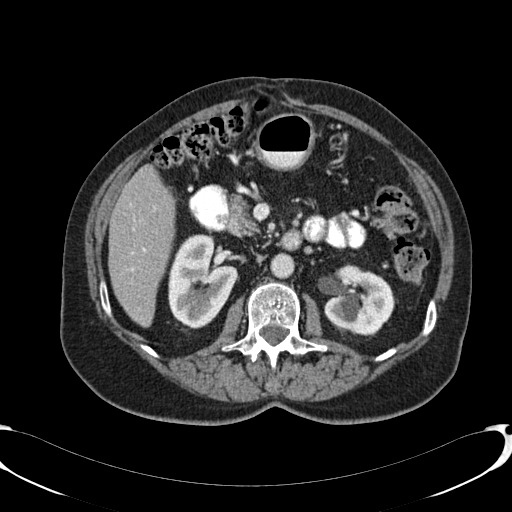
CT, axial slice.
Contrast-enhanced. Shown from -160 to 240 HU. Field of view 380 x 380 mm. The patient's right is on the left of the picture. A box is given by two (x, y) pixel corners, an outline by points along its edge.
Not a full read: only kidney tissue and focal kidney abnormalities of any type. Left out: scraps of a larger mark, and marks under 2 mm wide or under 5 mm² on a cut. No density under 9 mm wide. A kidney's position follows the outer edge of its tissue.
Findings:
Right kidney (166, 233)-(240, 330). Left kidney tissue: outline (346, 265) (353, 265) (354, 267) (361, 269) (362, 271) (372, 272) (373, 274) (380, 276) (382, 279) (384, 279) (391, 287) (392, 294) (394, 295) (394, 308) (387, 321) (381, 326) (376, 333) (360, 334) (354, 333) (353, 331) (341, 329) (340, 327) (334, 325) (327, 318) (325, 311) (326, 303) (330, 299) (336, 298) (337, 296) (344, 296) (341, 301) (341, 305) (344, 311) (344, 320) (346, 322) (352, 323) (357, 319) (359, 312) (365, 305) (366, 299) (368, 298) (368, 293) (364, 290) (363, 287) (351, 284) (344, 284) (339, 279) (335, 278) (335, 272) (338, 269) (345, 267), cut through its interpolar region.
Focal abnormality of the right kidney, at (187, 303)-(202, 320); only its edge is cut here. Focal abnormality of the left kidney, posteromedial part, 21 x 16 mm, at (340, 294)-(362, 324); about 5 HU inside, near water density, lower than the kidney tissue beside it (about 150 HU).
Impression: two marked focal abnormalities on this image.